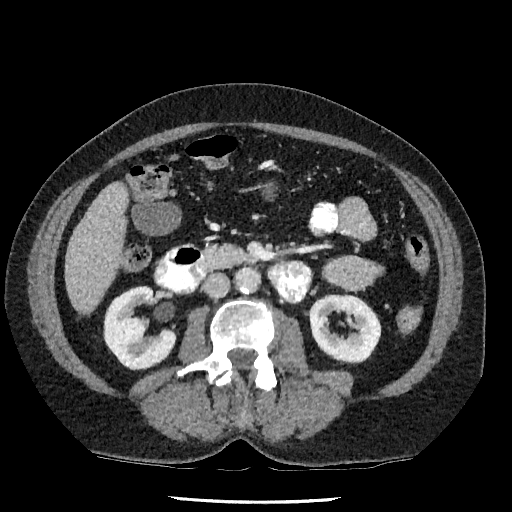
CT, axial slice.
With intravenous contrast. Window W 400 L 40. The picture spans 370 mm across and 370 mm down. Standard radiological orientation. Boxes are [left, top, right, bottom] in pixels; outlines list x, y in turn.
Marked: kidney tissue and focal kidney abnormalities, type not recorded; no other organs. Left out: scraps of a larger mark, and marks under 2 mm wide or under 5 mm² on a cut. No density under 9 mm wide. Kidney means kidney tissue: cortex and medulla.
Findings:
Right kidney tissue: [103, 285, 176, 371]; the slice crosses its middle third. The left renal parenchyma is at [308, 293, 382, 363].
No lesion is recorded in either kidney on this cut.